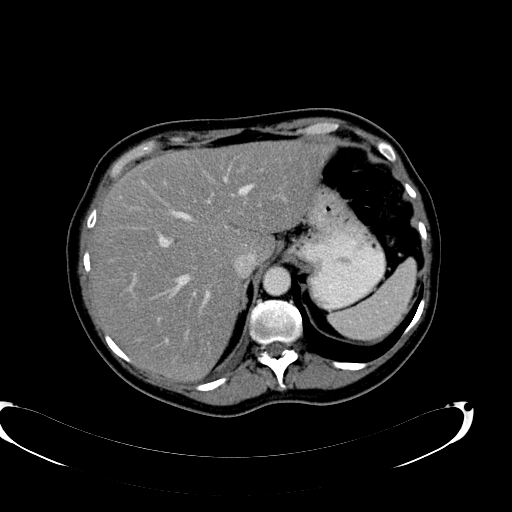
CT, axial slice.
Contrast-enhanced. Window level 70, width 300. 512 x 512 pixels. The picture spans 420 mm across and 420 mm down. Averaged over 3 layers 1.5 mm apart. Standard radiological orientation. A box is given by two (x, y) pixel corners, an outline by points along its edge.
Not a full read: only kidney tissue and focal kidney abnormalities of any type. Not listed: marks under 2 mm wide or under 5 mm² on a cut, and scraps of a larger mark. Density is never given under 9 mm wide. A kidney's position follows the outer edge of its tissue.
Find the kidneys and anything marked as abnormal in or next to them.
The slice lies above the level of the kidneys, by less than 3 cm; no kidney tissue is cut.